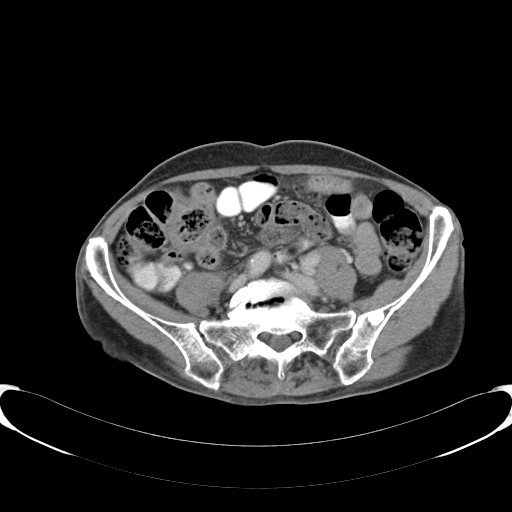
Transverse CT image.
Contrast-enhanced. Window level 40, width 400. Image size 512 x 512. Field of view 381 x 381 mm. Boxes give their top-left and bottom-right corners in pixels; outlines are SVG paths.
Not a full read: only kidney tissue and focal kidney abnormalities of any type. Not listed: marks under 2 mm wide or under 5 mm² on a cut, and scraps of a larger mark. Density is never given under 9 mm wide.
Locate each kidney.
No kidney is on this slice, which lies about 3 cm below the level of the kidneys.
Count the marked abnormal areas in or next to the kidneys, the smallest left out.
None.